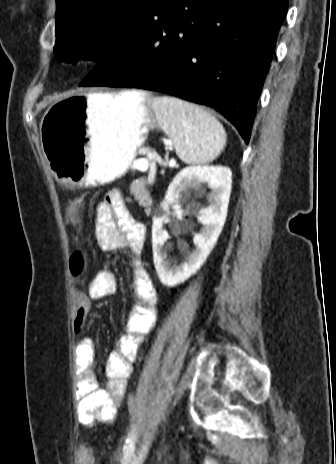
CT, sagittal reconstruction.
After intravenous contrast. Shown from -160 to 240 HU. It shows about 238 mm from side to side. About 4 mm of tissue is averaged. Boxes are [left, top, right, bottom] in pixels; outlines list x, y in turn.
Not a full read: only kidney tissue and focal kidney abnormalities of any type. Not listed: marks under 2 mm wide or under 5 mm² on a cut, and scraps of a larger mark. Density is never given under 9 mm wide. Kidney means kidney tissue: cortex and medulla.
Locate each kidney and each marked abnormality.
Left kidney tissue: outline [199, 166, 227, 167, 232, 171, 232, 190, 228, 201, 228, 210, 225, 223, 216, 237, 215, 244, 211, 250, 211, 253, 199, 269, 189, 278, 181, 281, 178, 284, 166, 285, 161, 280, 155, 266, 155, 260, 152, 251, 152, 220, 154, 216, 159, 217, 165, 215, 163, 225, 164, 245, 167, 253, 176, 263, 180, 264, 194, 253, 197, 245, 196, 238, 203, 228, 203, 224, 200, 217, 208, 206, 209, 199, 213, 192, 212, 189, 206, 185, 191, 185, 179, 195, 175, 203, 170, 206, 166, 211, 163, 210, 162, 204, 167, 196, 167, 192, 170, 186, 180, 172, 188, 167].
9 x 8 mm abnormality of the left kidney, anterior interpolar region, at [151, 204, 165, 218].